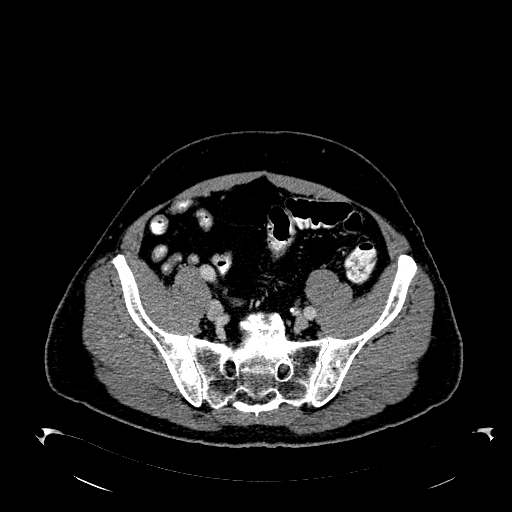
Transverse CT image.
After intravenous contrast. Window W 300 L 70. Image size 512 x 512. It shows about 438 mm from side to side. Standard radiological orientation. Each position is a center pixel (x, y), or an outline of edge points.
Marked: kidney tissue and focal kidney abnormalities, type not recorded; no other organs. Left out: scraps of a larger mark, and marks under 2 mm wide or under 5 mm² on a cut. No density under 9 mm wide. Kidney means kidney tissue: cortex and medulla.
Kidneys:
The slice lies below the level of the kidneys, by about 8 cm; no kidney tissue is cut.